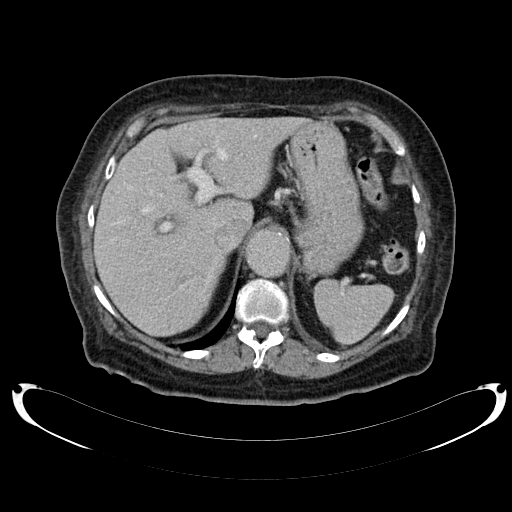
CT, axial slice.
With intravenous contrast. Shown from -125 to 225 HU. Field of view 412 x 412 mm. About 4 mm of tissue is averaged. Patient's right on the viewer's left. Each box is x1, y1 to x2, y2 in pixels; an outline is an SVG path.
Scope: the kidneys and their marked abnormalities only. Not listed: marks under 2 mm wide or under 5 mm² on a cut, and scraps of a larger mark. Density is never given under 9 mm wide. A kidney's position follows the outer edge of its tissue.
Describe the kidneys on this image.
No kidney is on this slice, which lies less than 3 cm above the level of the kidneys.